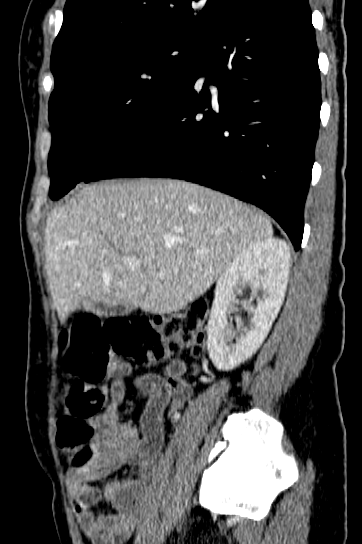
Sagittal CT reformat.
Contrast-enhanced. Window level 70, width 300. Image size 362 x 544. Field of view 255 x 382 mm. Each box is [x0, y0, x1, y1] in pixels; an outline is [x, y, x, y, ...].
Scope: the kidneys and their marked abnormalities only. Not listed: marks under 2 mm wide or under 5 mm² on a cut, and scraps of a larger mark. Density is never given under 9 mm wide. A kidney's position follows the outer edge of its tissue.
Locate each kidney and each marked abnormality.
Right kidney [204, 237, 292, 373].
The right kidney shows no marked abnormality here.